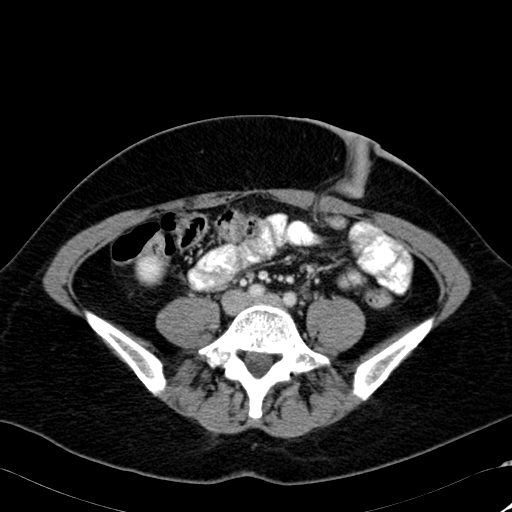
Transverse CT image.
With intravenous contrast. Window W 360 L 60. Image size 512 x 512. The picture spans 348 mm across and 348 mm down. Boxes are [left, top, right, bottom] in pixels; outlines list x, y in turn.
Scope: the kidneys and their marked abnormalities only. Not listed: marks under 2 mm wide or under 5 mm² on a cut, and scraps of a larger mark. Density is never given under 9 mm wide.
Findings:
Right kidney [135, 254, 166, 287], cut through its lower pole. No left kidney on this image.
The right kidney shows no marked abnormality here.